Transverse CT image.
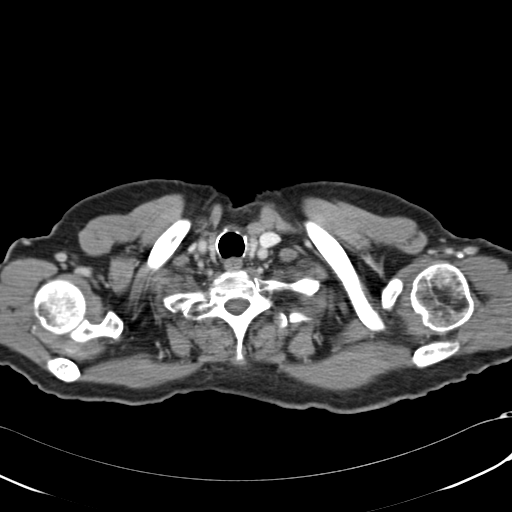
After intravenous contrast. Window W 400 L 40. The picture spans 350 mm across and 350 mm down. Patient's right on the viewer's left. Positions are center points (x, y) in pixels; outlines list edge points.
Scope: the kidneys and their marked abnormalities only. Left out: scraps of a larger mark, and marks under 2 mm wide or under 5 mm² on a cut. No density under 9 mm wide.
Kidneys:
The slice lies above the level of the kidneys, by roughly 27 cm; no kidney tissue is cut.